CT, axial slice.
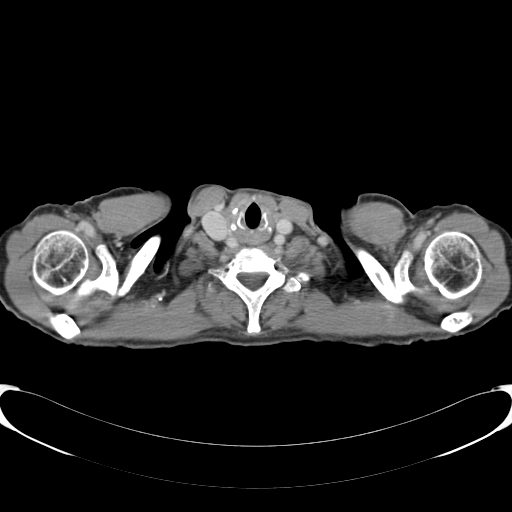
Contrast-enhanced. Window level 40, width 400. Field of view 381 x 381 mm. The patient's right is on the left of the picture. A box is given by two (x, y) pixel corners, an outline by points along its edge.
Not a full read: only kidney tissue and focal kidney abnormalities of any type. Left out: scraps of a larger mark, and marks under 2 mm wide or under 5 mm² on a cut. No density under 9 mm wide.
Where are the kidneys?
The slice lies above the level of the kidneys, by about 25 cm; no kidney tissue is cut.
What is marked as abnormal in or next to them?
None.